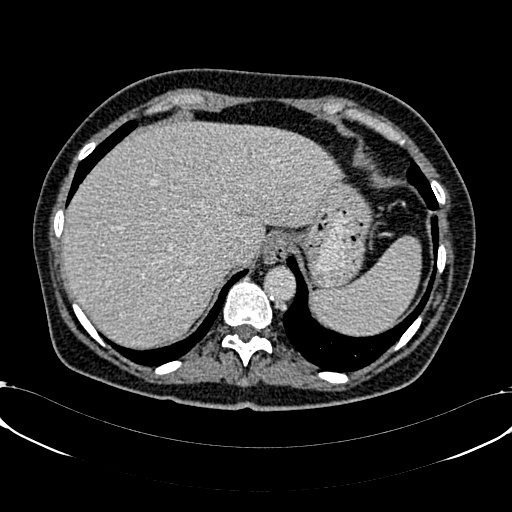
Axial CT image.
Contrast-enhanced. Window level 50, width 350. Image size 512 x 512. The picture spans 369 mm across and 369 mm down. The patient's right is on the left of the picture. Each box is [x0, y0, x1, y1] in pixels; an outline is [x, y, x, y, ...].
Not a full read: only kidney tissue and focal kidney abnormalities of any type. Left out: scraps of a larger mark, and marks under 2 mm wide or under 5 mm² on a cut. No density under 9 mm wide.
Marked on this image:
This slice is about 3 cm above the level of the kidneys and shows no kidney.